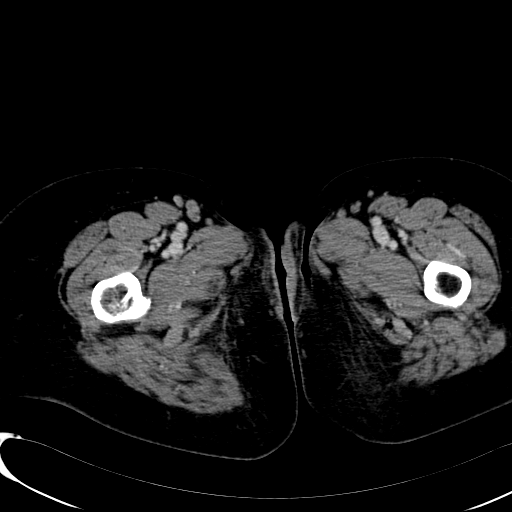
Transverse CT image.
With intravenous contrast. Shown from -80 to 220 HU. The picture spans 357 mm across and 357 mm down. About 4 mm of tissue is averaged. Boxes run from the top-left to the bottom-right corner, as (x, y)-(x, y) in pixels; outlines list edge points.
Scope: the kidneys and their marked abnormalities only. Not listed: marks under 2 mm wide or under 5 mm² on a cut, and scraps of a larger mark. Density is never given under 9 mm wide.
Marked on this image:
No kidney is on this slice, which lies roughly 23 cm below the level of the kidneys.